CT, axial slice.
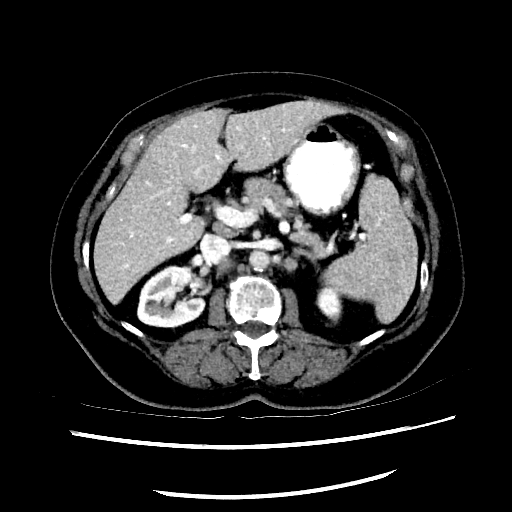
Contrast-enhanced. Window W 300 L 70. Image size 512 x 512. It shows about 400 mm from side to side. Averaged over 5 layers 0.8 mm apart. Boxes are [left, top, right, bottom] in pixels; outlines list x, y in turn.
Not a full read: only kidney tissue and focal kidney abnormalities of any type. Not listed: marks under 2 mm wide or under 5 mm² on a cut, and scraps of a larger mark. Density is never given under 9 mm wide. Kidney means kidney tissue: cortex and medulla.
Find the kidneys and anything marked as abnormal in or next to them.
The right renal parenchyma is at [135, 265, 208, 330]; the slice crosses its mid portion. The left renal parenchyma is at [317, 288, 343, 320], at the level of its upper pole.
0.5 x 0.5 cm abnormality of the right kidney, lateral part, at [146, 299, 155, 307].
The left kidney shows no marked abnormality here.